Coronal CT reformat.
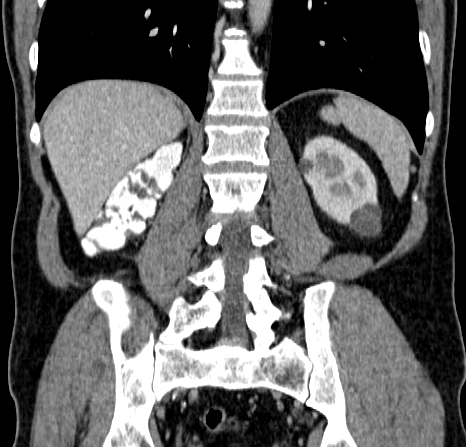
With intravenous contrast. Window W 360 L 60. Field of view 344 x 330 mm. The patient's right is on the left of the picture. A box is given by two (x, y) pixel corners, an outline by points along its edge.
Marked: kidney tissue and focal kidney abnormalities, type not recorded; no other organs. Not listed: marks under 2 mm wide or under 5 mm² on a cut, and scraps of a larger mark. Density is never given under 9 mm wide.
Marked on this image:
The right kidney is not seen on this cut. Left kidney tissue: outline (316, 136) (332, 136) (335, 140) (341, 142) (354, 152) (369, 167) (373, 173) (373, 176) (376, 179) (377, 203) (371, 204) (368, 202) (360, 210) (356, 210) (351, 215) (349, 224) (341, 223) (323, 211) (313, 197) (311, 187) (304, 178) (304, 174) (312, 169) (313, 164) (308, 159) (303, 159) (302, 154) (308, 146) (308, 144) (312, 142).
Focal abnormality of the left kidney, medial upper pole, 13 by 12 mm, at (297, 157)-(315, 176); attenuation near 15 HU, hypodense to the adjacent parenchyma (125 HU). Focal abnormality of the left kidney, lateral part, 27 by 25 mm, at (348, 201)-(383, 239); average density 20 HU, hypodense to the adjacent parenchyma (145 HU).
Summary: two marked focal abnormalities, the largest 27 by 25 mm on the left.